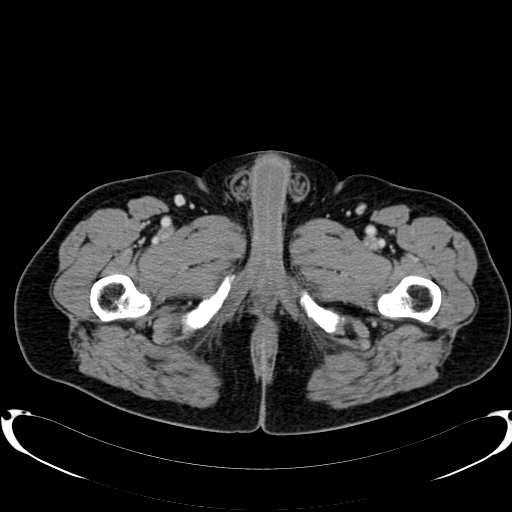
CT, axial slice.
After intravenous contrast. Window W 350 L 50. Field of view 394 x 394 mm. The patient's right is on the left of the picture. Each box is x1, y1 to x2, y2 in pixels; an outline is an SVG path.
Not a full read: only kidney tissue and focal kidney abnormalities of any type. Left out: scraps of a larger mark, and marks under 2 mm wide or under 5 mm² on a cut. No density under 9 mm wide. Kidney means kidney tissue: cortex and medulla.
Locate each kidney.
This slice is roughly 24 cm below the level of the kidneys and shows no kidney.
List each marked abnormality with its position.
None.